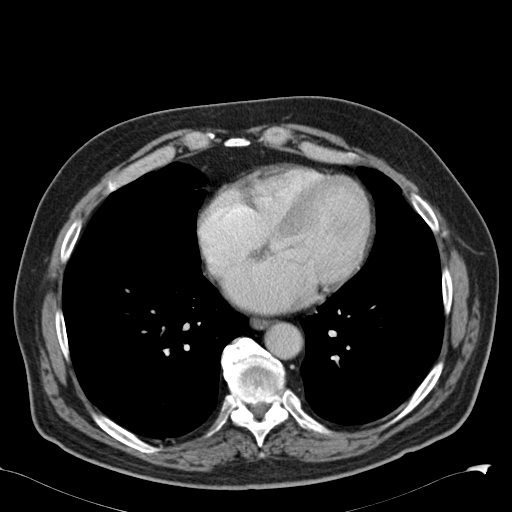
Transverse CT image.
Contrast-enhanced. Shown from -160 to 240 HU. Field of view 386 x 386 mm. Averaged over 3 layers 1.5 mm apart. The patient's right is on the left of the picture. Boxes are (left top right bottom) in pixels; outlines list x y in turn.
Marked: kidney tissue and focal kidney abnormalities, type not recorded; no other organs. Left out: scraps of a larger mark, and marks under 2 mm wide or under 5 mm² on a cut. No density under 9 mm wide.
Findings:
No kidney is on this slice, which lies about 12 cm above the level of the kidney.